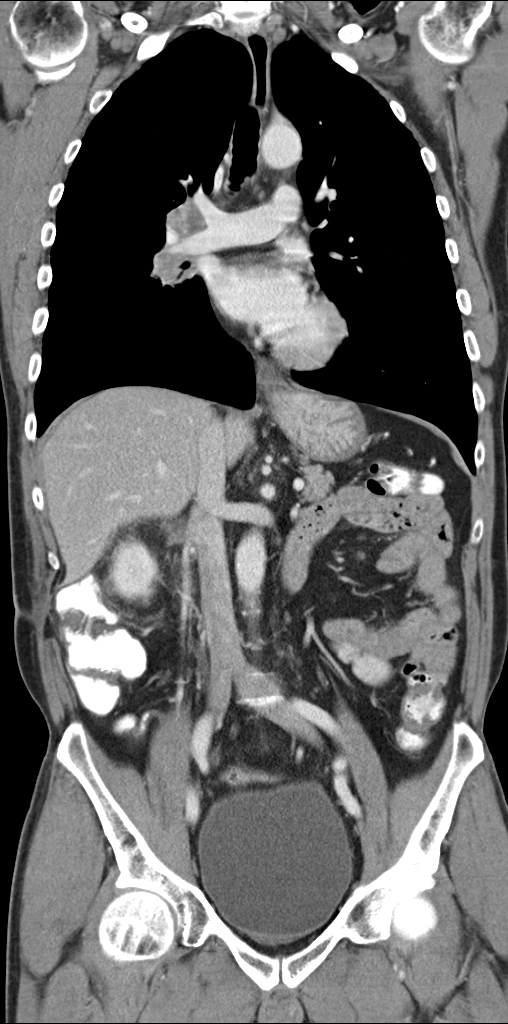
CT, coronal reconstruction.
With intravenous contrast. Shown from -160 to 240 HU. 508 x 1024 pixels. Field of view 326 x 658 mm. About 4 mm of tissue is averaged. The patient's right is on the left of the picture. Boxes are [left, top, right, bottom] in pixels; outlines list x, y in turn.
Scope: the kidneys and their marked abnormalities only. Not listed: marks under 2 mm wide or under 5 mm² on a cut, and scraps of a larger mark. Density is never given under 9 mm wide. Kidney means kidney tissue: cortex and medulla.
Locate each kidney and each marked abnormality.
The right renal parenchyma is at [112, 540, 158, 601]. No left kidney on this image.